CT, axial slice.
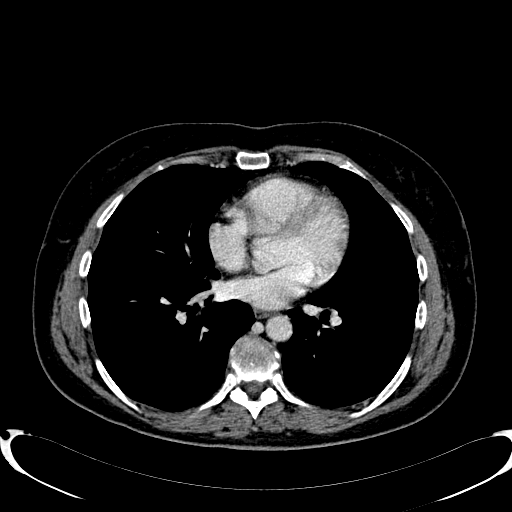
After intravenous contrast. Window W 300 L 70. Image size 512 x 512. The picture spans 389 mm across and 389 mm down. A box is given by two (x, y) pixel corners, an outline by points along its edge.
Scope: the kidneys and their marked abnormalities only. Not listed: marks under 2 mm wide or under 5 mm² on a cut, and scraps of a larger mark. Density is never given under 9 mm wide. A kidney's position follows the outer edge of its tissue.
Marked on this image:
The slice lies above the level of the kidneys, by about 10 cm; no kidney tissue is cut.